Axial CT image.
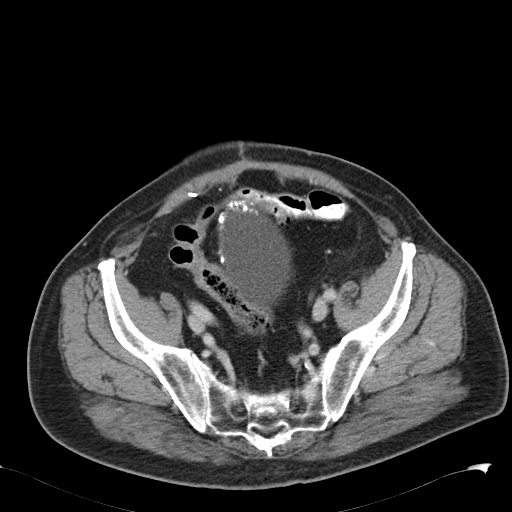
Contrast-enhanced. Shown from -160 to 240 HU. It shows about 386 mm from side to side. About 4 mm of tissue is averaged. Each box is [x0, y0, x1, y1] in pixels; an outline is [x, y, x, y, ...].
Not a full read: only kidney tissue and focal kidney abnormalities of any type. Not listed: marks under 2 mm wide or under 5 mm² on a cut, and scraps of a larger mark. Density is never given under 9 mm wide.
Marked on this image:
No kidney is on this slice, which lies about 8 cm below the level of the kidney.